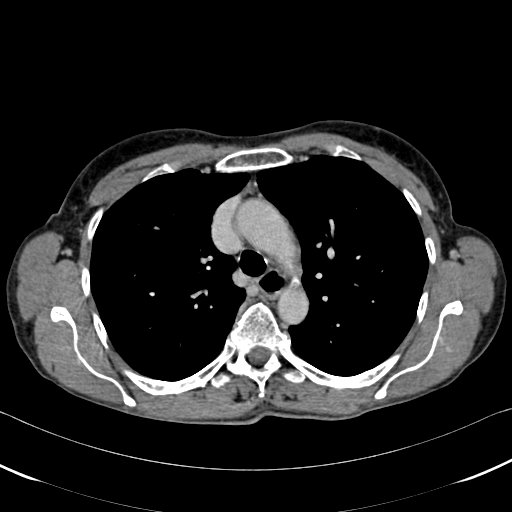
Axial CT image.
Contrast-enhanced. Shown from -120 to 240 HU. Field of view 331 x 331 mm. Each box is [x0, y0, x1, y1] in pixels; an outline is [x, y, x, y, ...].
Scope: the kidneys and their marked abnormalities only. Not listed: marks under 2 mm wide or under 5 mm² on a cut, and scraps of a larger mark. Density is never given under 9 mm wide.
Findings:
The slice lies above the level of the kidneys, by roughly 17 cm; no kidney tissue is cut.